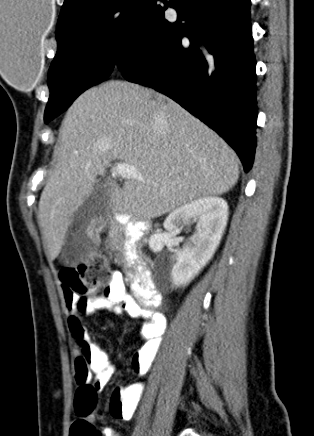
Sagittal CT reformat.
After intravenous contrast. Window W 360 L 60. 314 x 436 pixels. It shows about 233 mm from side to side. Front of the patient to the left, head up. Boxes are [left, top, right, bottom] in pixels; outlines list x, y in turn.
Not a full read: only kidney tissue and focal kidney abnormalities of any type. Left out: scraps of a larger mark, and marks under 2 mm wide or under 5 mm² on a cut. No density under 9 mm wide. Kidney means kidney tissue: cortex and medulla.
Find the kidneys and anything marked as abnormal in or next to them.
Right kidney tissue: outline [204, 196, 220, 197, 226, 202, 229, 207, 229, 217, 226, 228, 222, 239, 210, 261, 189, 283, 183, 286, 178, 286, 172, 280, 171, 271, 174, 260, 173, 254, 171, 250, 183, 245, 186, 242, 194, 230, 195, 224, 193, 223, 182, 232, 166, 232, 164, 228, 164, 221, 168, 214, 177, 207].
No focal abnormality is recorded in the right kidney on this cut.